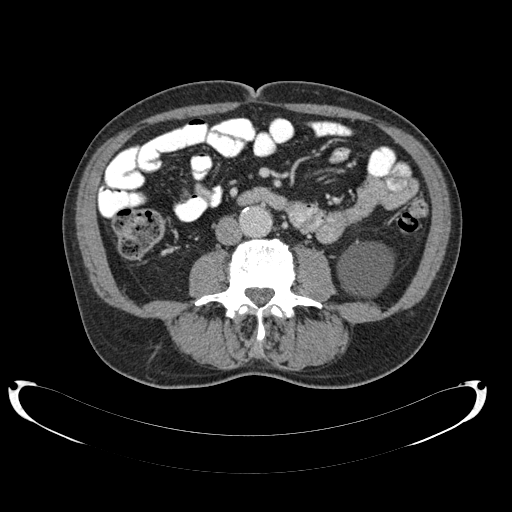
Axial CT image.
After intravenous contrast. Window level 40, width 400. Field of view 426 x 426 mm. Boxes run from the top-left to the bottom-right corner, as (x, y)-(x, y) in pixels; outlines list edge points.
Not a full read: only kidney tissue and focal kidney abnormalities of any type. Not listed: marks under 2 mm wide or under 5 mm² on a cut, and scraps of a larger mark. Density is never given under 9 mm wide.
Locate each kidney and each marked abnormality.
No right kidney on this image. No left kidney tissue is outlined on this cut, only the focal abnormality.
| Finding | Site and notes | Size | Density | Location |
|---|---|---|---|---|
| focal abnormality, left kidney | - | 54 x 47 mm | average density 5 HU, close to water in density | outline (376, 240) (382, 241) (388, 247) (392, 248) (392, 251) (395, 253) (395, 267) (391, 277) (391, 282) (388, 285) (388, 287) (384, 289) (378, 297) (355, 298) (340, 288) (340, 282) (336, 274) (338, 260) (343, 252) (354, 243) |